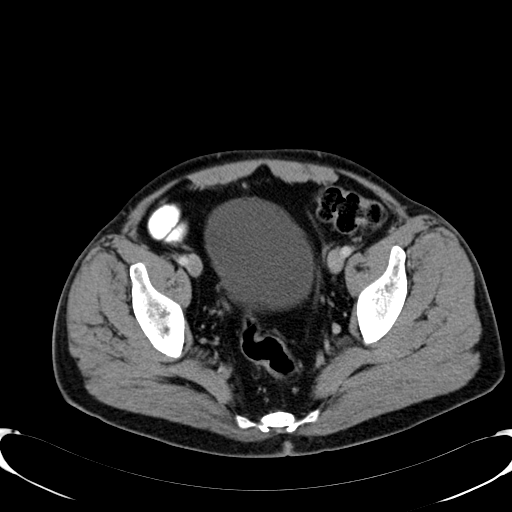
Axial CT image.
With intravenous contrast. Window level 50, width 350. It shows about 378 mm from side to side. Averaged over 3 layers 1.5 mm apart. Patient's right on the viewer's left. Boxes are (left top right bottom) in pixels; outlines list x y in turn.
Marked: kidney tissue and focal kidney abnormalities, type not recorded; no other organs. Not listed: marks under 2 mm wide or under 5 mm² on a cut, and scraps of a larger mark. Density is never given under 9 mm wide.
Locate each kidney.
No kidney is on this slice, which lies about 10 cm below the level of the kidney.
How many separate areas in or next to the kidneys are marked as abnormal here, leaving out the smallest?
None.